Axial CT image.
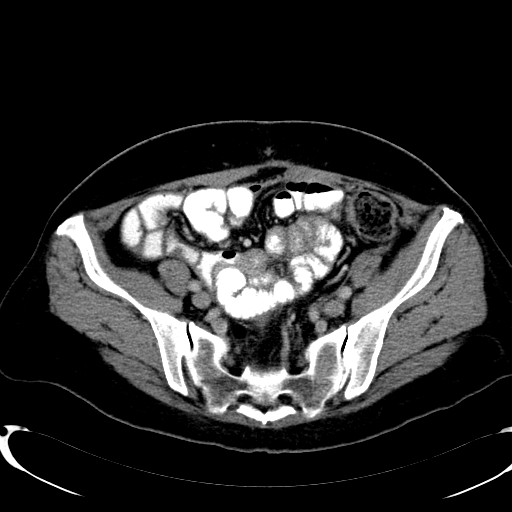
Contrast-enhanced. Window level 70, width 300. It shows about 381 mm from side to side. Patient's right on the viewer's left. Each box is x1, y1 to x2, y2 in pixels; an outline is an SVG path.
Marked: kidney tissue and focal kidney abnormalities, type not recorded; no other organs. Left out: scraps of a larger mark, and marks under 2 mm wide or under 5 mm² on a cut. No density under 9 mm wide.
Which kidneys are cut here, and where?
No kidney is on this slice, which lies roughly 8 cm below the level of the kidneys.
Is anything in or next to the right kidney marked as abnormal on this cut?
No.
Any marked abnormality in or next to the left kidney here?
No.